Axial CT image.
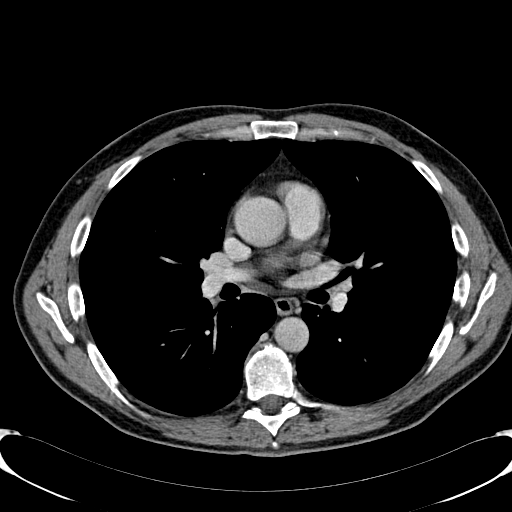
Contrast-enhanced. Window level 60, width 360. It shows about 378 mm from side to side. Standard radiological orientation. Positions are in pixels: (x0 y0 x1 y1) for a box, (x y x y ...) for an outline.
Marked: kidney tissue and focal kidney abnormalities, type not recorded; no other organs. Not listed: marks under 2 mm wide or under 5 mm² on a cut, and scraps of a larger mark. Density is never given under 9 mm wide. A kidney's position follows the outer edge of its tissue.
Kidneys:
No kidney is on this slice, which lies roughly 15 cm above the level of the kidney.